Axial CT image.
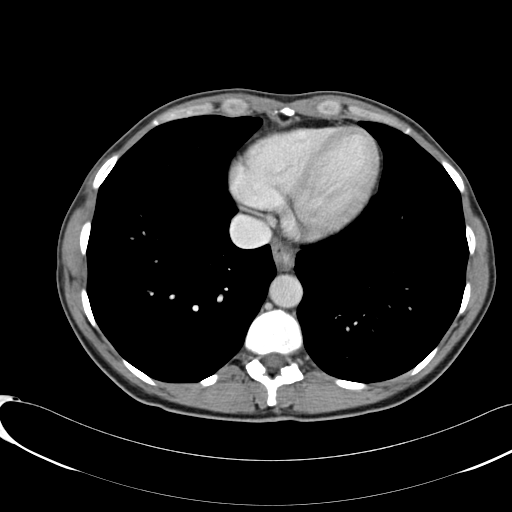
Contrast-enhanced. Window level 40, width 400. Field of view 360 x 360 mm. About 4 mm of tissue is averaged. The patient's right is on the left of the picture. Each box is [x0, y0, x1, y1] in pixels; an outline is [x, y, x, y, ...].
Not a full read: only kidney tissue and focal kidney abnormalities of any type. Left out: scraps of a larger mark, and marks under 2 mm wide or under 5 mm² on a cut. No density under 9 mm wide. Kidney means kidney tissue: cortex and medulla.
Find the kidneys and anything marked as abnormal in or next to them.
The slice lies above the level of the kidneys, by roughly 3 cm; no kidney tissue is cut.